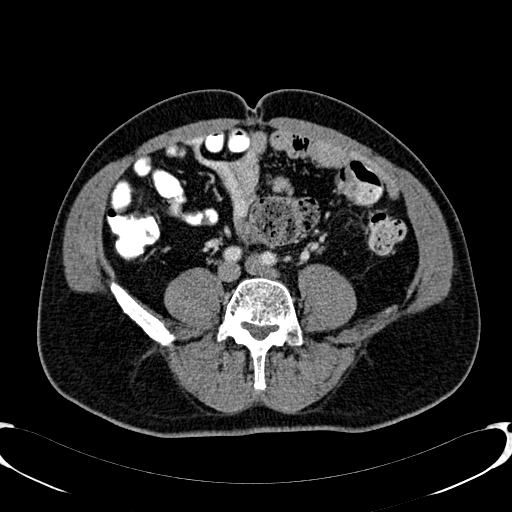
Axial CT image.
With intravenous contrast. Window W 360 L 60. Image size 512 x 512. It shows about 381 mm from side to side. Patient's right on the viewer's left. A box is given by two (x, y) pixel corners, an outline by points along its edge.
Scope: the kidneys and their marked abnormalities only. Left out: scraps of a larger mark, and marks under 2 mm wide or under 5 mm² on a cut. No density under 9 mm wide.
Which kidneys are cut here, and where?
The slice lies below the level of the kidneys, by about 5 cm; no kidney tissue is cut.
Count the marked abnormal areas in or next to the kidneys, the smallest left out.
None.